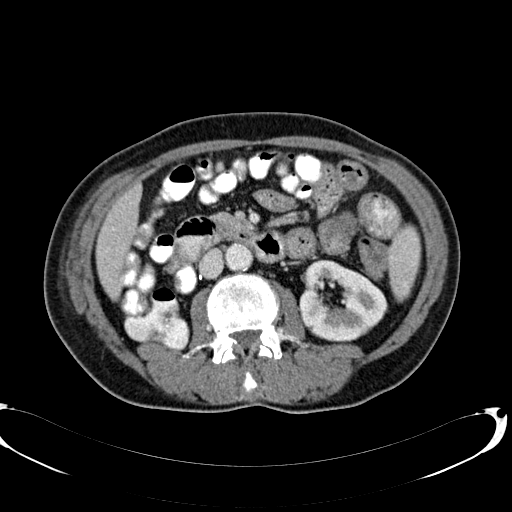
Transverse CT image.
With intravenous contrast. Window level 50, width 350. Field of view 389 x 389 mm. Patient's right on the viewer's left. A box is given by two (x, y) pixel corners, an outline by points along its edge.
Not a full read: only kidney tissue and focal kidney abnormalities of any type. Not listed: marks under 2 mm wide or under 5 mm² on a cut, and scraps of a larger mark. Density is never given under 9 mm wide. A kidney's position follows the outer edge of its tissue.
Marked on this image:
The right kidney is absent. Left kidney (298, 259)-(389, 344).